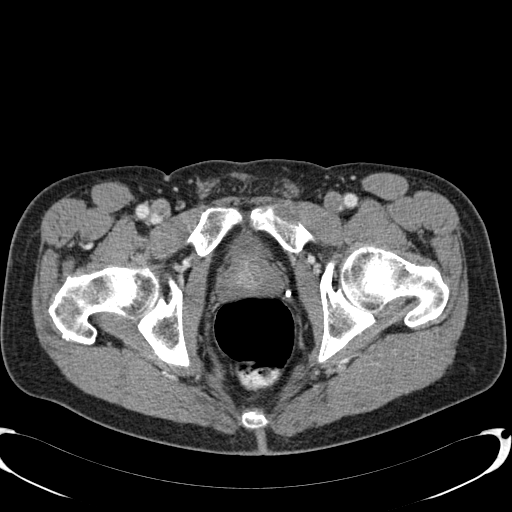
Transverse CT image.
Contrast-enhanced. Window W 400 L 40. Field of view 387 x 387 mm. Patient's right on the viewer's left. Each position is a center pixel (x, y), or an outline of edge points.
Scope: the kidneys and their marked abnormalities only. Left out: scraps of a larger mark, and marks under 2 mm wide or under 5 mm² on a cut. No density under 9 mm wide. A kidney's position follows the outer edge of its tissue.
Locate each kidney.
The slice lies below the level of the kidney, by about 24 cm; no kidney tissue is cut.
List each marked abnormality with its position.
None.